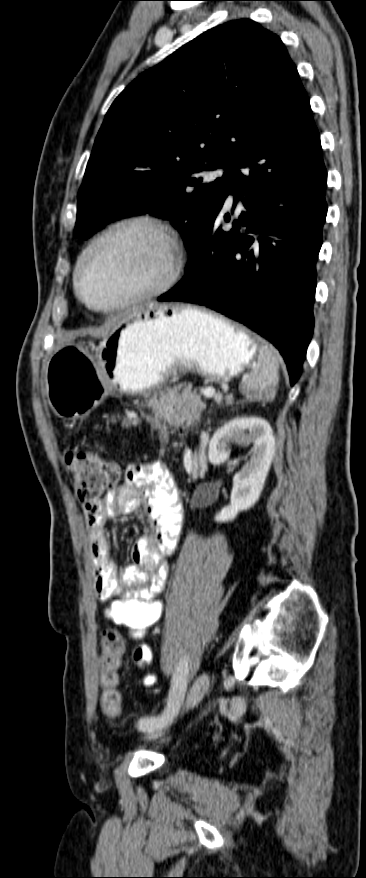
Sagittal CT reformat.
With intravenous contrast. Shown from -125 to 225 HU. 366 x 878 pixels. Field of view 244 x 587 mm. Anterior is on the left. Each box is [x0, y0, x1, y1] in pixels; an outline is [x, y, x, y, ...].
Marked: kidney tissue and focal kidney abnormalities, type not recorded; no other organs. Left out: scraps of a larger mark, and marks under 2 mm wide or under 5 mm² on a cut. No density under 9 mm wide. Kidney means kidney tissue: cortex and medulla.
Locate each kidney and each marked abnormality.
Left kidney tissue: [207, 413, 276, 523].
- Lesion of the left kidney, at [196, 536, 210, 542]; only its edge is cut here.